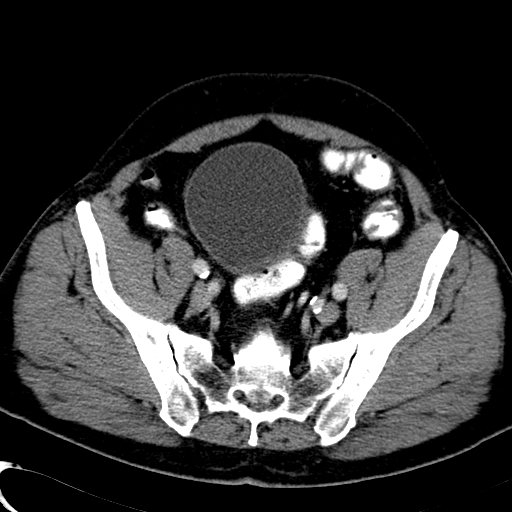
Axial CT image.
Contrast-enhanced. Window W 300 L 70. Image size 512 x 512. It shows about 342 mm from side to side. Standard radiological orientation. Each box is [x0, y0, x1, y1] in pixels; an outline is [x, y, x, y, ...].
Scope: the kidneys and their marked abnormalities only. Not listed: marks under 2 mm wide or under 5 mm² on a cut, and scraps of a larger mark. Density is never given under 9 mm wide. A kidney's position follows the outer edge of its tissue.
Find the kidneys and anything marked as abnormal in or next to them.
No kidney is on this slice, which lies about 8 cm below the level of the kidneys.